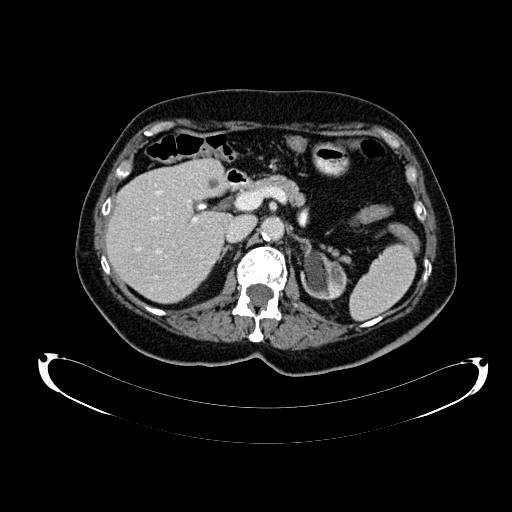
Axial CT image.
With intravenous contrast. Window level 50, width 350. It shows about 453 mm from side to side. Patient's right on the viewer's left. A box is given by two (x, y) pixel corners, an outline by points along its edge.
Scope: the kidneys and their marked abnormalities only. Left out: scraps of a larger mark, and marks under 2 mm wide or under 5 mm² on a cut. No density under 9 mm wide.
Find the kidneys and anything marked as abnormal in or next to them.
The right kidney ends at about this level. Left kidney (298, 260)-(348, 302), at the level of its interpolar region.
The left kidney shows no marked abnormality here.